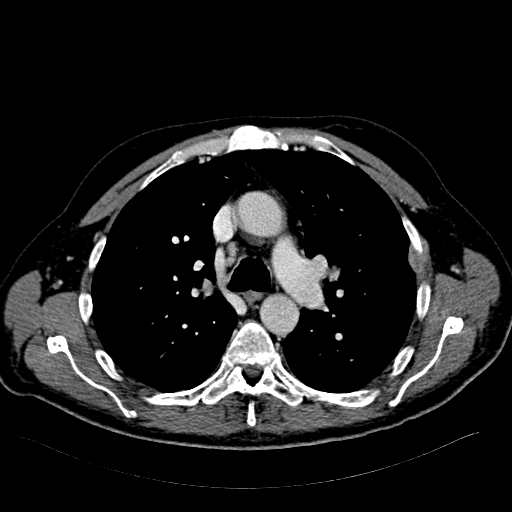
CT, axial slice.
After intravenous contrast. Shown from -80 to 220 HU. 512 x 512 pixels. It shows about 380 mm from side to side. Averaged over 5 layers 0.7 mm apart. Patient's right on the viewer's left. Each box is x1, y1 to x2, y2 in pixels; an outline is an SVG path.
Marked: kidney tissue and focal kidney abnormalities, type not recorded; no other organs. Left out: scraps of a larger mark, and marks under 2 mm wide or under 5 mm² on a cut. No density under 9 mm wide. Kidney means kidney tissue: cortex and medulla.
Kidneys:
This slice is roughly 18 cm above the level of the kidneys and shows no kidney.